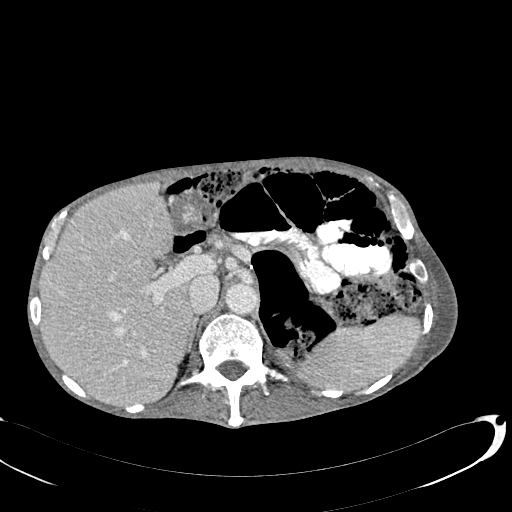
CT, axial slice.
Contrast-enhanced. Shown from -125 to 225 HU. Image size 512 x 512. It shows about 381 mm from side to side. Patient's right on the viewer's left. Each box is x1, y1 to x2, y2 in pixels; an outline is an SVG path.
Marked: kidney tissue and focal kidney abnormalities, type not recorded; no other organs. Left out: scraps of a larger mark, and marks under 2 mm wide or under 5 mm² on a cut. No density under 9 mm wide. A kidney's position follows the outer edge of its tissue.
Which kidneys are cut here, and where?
This slice is less than 3 cm above the level of the kidney and shows no kidney.
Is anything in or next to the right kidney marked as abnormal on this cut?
No.
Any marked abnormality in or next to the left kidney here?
No.